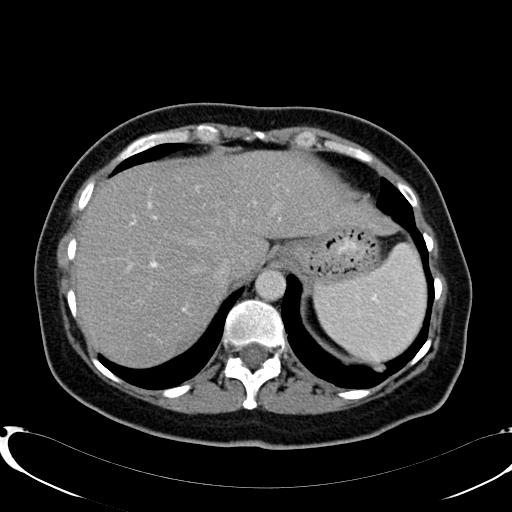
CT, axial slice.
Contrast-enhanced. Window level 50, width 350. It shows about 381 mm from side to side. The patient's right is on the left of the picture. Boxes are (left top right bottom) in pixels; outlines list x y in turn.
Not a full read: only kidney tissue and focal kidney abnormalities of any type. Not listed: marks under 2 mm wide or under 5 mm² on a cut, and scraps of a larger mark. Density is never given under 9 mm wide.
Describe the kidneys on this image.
The slice lies above the level of the kidneys, by less than 3 cm; no kidney tissue is cut.